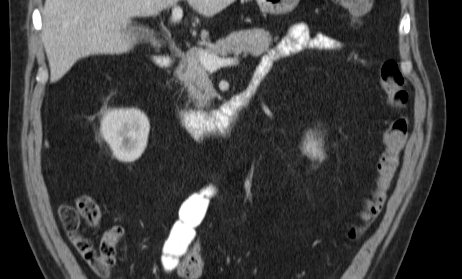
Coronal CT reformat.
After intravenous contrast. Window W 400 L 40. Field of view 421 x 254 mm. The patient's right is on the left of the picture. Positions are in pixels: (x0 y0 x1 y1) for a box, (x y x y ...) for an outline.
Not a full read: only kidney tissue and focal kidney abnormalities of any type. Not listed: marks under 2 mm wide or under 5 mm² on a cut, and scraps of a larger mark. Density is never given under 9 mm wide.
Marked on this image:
The right renal parenchyma is at (98 106 152 165). Left kidney tissue: (300 133 327 161).
[{"finding": "focal abnormality", "kidney": "right", "size": "10 x 6 mm", "location": "(122 135 131 148)"}]
No focal abnormality is recorded in the left kidney on this cut.